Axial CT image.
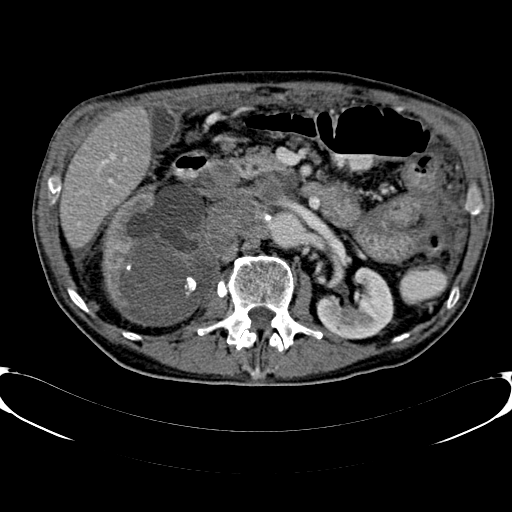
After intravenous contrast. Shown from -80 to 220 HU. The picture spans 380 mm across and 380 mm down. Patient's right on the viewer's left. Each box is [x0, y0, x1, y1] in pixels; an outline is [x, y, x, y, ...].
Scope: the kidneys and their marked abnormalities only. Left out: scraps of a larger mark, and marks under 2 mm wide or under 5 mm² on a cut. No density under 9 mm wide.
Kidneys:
Right kidney tissue: outline [146, 188, 155, 189, 154, 204, 150, 209, 147, 210, 146, 213, 140, 214, 133, 218, 129, 223, 128, 234, 131, 238, 136, 240, 127, 251, 119, 253, 117, 255, 114, 263, 113, 275, 116, 290, 124, 305, 133, 316, 143, 322, 149, 323, 148, 325, 134, 323, 136, 322, 125, 317, 119, 312, 105, 289, 103, 271, 104, 237, 106, 230, 109, 227, 110, 221, 119, 207, 124, 202, 130, 199, 140, 190]. The left renal parenchyma is at [315, 265, 395, 342], cut through its mid portion.
Focal abnormality of the right kidney, 78 by 68 mm, outline [157, 235, 164, 238, 180, 252, 193, 249, 199, 243, 205, 242, 212, 248, 216, 263, 216, 270, 212, 286, 202, 303, 191, 315, 174, 324, 147, 323, 142, 322, 132, 316, 119, 297, 114, 283, 114, 262, 117, 254, 126, 251, 136, 240, 142, 240]; attenuation near 35 HU, hypodense to the adjacent parenchyma (65 HU), partly over 300 HU.